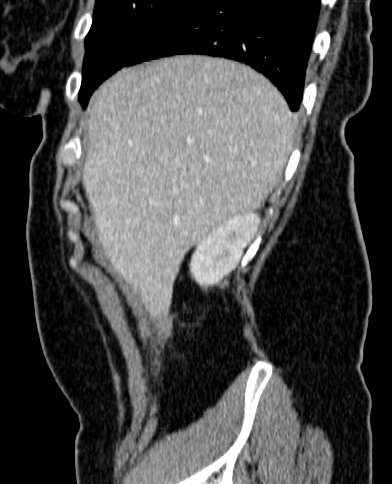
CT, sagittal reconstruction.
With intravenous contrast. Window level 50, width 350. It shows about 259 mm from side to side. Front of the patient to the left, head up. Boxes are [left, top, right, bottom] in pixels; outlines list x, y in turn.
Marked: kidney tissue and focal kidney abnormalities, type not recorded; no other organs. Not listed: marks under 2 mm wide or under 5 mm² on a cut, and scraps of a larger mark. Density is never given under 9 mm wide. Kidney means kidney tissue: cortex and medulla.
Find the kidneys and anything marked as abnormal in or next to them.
The right renal parenchyma is at [188, 212, 262, 291].
No focal abnormality is marked in the right kidney on this image.